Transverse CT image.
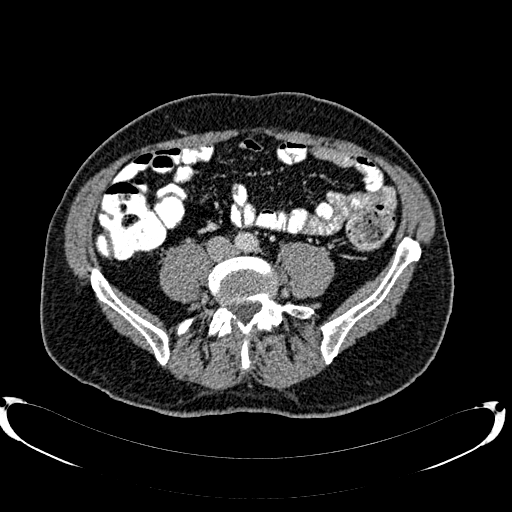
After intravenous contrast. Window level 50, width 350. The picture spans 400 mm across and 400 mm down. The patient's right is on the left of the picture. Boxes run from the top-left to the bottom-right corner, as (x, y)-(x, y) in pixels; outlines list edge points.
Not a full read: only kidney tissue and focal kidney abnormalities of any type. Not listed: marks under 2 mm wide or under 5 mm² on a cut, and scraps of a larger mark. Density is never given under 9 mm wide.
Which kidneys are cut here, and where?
No kidney is on this slice, which lies about 4 cm below the level of the kidneys.
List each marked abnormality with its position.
None.